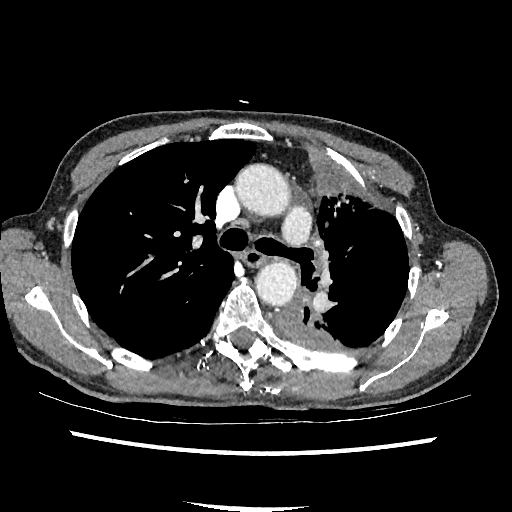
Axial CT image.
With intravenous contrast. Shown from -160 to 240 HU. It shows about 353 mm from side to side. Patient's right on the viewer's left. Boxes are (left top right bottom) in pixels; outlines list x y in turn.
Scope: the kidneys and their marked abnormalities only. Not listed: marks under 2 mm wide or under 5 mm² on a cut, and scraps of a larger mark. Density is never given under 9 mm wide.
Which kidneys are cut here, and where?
The slice lies above the level of the kidneys, by about 16 cm; no kidney tissue is cut.
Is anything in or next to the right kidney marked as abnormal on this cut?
No.
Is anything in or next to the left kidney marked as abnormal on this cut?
No.